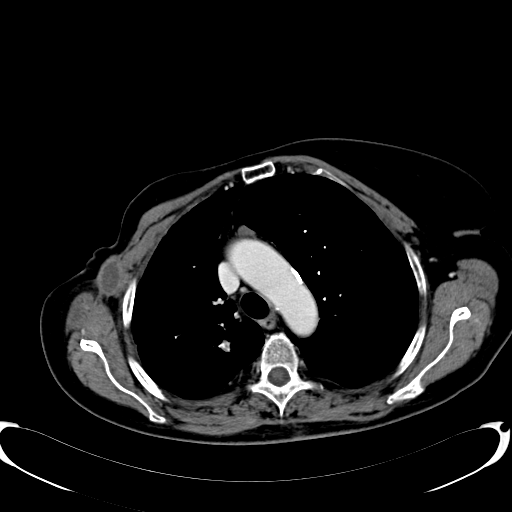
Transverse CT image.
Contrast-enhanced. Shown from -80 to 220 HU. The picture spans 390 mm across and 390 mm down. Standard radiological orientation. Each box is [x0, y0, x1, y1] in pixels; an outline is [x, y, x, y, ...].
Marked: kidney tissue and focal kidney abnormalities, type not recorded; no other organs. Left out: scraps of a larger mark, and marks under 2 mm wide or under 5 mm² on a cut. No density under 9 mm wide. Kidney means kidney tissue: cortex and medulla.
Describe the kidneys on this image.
This slice is roughly 20 cm above the level of the kidney and shows no kidney.